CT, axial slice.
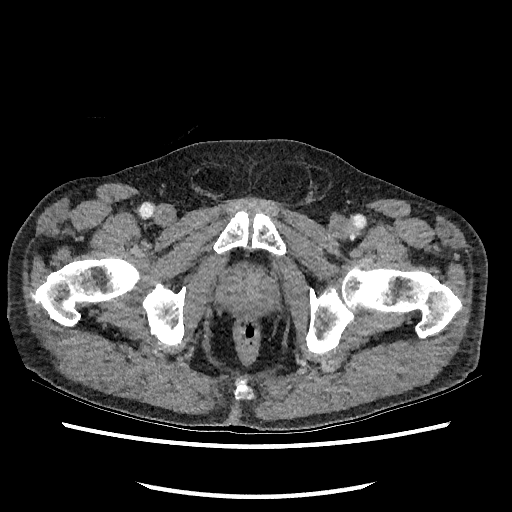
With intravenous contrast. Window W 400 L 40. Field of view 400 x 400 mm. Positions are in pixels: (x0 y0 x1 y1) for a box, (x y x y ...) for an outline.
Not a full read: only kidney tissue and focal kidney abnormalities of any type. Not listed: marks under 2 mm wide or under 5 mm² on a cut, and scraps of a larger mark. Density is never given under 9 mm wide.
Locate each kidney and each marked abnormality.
No kidney is on this slice, which lies about 20 cm below the level of the kidneys.